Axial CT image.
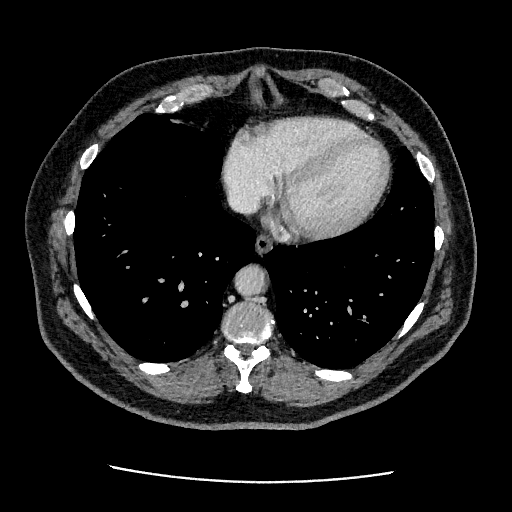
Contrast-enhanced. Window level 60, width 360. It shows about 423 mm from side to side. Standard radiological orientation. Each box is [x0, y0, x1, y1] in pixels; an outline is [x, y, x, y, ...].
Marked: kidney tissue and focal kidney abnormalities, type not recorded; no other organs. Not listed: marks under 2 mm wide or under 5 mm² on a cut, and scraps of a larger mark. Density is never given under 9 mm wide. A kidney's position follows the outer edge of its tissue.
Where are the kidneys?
The slice lies above the level of the kidneys, by roughly 7 cm; no kidney tissue is cut.
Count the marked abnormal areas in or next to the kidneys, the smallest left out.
None.